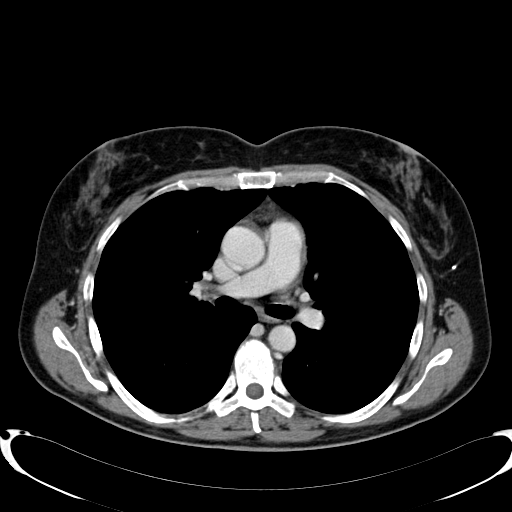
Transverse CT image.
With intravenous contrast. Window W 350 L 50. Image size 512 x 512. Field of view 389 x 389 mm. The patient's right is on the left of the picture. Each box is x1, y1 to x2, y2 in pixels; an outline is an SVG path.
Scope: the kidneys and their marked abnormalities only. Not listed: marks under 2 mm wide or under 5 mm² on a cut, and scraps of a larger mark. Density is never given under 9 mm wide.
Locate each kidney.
This slice is about 14 cm above the level of the kidneys and shows no kidney.
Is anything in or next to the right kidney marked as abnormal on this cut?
No.
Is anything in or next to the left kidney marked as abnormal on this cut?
No.